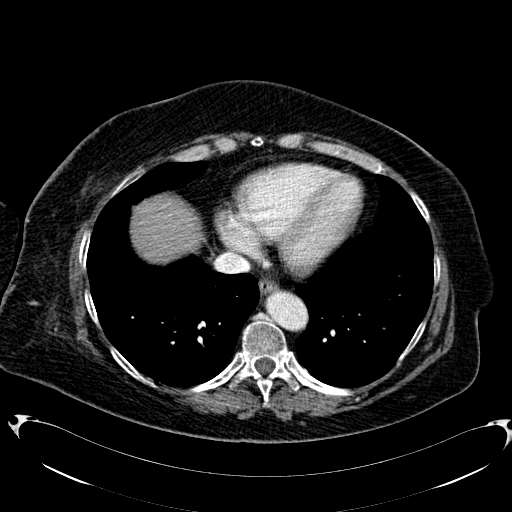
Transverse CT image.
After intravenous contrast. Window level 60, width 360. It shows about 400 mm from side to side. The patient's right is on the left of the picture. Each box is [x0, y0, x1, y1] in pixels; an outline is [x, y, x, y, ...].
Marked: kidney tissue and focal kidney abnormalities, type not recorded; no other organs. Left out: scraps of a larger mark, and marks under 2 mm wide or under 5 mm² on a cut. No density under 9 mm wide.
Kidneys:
No kidney is on this slice, which lies about 8 cm above the level of the kidneys.